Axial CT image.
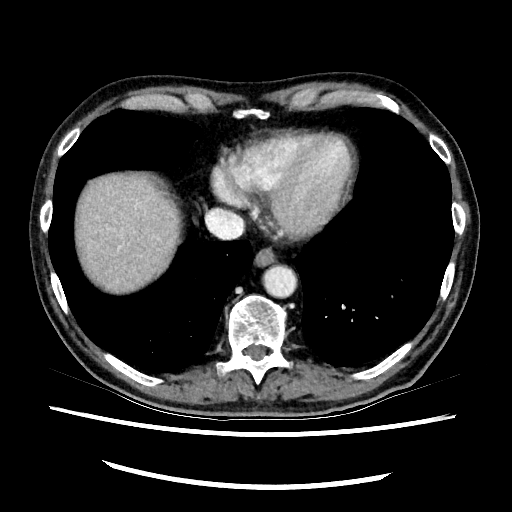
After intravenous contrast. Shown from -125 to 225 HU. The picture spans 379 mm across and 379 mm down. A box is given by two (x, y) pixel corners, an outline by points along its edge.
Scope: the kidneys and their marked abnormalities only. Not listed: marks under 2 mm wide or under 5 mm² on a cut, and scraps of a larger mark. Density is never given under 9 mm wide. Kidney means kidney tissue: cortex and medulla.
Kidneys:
This slice is roughly 7 cm above the level of the kidneys and shows no kidney.